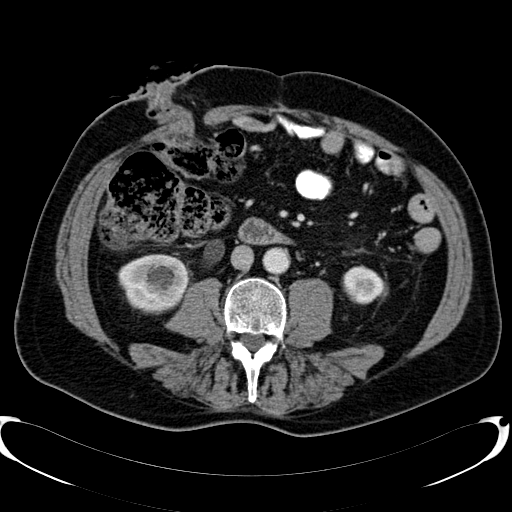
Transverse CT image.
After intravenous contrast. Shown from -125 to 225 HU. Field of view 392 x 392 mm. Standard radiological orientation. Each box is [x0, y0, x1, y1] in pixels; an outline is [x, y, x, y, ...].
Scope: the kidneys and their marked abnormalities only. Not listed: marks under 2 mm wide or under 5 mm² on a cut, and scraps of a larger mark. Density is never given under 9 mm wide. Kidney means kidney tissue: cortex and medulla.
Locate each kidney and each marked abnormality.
Right kidney [117, 253, 190, 314], at the level of its lower pole. Left kidney [342, 264, 387, 305], at the level of its lower pole.
No focal lesion is recorded in either kidney on this cut.